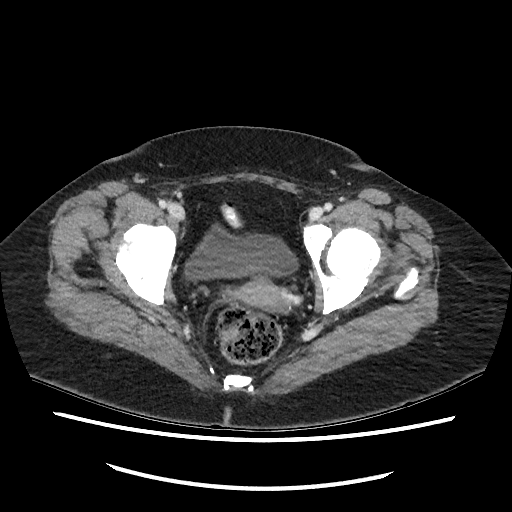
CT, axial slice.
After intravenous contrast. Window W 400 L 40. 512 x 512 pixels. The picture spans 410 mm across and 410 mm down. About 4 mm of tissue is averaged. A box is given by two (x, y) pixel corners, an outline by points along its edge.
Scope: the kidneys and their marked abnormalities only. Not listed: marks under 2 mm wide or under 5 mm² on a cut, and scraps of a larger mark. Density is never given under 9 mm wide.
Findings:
This slice is about 12 cm below the level of the kidneys and shows no kidney.